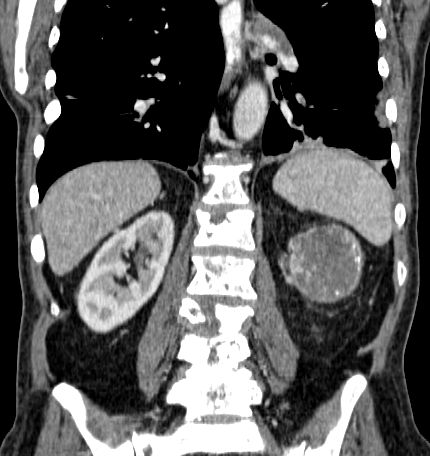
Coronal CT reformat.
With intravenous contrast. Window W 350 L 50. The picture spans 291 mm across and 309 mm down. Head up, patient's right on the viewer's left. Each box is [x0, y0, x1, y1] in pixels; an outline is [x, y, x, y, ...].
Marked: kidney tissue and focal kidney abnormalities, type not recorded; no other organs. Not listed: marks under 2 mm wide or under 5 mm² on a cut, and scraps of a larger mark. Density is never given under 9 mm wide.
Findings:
Right kidney [76, 208, 175, 334]. No left kidney tissue is outlined on this cut, only the focal lesion.
Focal lesion of the left kidney, 5.5 x 5.3 cm, outline [332, 224, 342, 226, 357, 237, 364, 261, 362, 264, 362, 274, 356, 283, 354, 291, 340, 301, 334, 301, 332, 303, 321, 303, 319, 301, 312, 301, 303, 294, 301, 294, 296, 289, 296, 287, 289, 279, 289, 275, 291, 273, 288, 268, 289, 268, 285, 265, 284, 260, 292, 255, 288, 250, 288, 242, 291, 241, 294, 237, 303, 232, 306, 232, 310, 228, 320, 228, 322, 226, 330, 226]; attenuation near 50 HU.
The right kidney shows no marked focal lesion here.